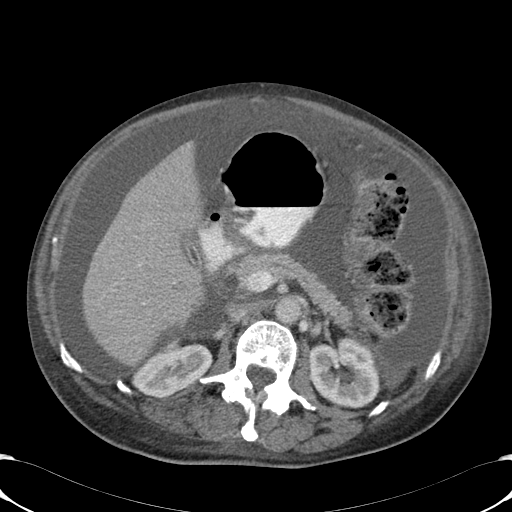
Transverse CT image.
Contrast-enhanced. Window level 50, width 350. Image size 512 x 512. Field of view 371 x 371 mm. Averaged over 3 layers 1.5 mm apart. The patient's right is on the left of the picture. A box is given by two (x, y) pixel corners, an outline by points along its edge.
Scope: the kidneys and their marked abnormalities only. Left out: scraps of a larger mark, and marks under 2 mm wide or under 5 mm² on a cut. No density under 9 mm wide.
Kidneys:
Right kidney tissue: outline (174, 342) (178, 342) (180, 346) (204, 346) (213, 357) (213, 362) (211, 363) (211, 366) (207, 369) (206, 373) (202, 374) (197, 379) (195, 384) (191, 385) (189, 388) (183, 389) (182, 391) (178, 391) (170, 396) (150, 396) (139, 391) (137, 387) (134, 385) (134, 377) (135, 374) (138, 372) (139, 368) (143, 366) (150, 357) (162, 351) (168, 345) (173, 344), at the level of its upper pole. Left kidney tissue: outline (343, 339) (353, 340) (359, 345) (367, 348) (373, 355) (376, 364) (376, 393) (370, 402) (364, 406) (357, 408) (342, 406) (329, 400) (317, 389) (311, 376) (310, 355) (312, 351) (318, 346) (326, 345) (334, 349) (339, 345).
No focal abnormality is recorded in either kidney on this cut.